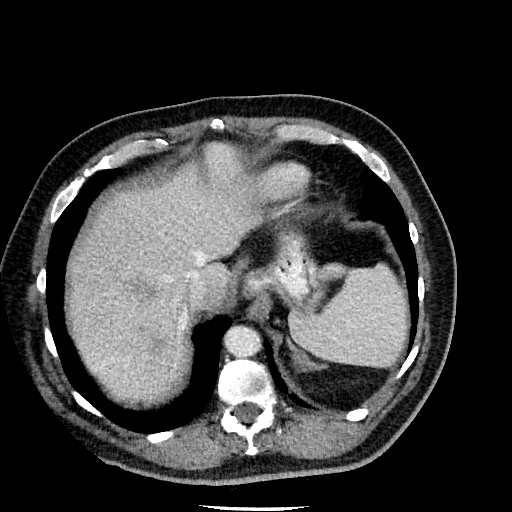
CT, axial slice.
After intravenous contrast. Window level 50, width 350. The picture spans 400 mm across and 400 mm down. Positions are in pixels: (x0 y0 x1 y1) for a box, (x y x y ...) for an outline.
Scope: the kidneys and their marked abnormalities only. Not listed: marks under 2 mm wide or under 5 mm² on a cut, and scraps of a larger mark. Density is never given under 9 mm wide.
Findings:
The slice lies above the level of the kidney, by less than 3 cm; no kidney tissue is cut.